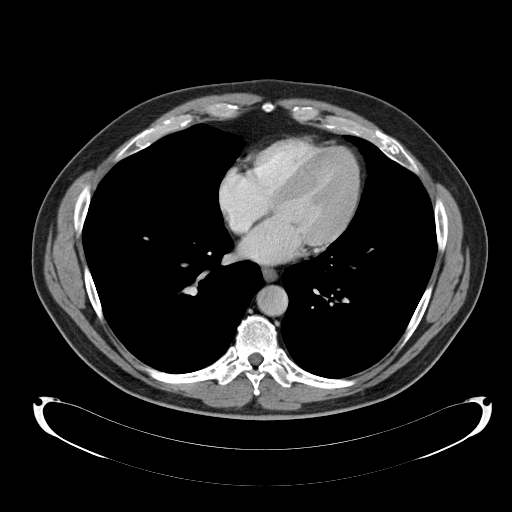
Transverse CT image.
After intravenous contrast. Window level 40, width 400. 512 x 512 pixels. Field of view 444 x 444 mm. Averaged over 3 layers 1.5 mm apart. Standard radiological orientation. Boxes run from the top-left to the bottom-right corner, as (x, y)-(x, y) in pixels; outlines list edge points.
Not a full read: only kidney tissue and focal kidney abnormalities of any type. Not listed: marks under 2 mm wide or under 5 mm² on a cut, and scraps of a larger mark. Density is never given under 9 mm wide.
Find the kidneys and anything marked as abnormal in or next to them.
The slice lies above the level of the kidneys, by about 12 cm; no kidney tissue is cut.